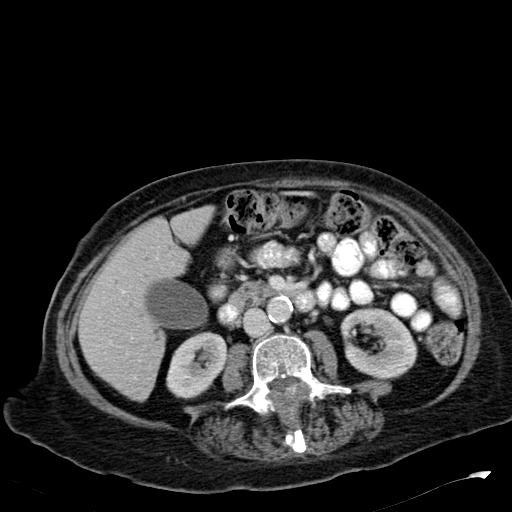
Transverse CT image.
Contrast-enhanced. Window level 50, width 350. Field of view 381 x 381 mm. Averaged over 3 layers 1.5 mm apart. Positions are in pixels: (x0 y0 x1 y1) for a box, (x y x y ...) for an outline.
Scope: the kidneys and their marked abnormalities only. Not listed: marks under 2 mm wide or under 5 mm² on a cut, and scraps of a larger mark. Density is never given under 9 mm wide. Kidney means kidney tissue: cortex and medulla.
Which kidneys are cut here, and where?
Right kidney (165 330 229 400); the slice crosses its lower pole. Left kidney tissue: (339 307 419 381).
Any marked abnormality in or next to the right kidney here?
Yes. Right renal focal lesion, at (172 352 177 357); under 5 mm on this cut.
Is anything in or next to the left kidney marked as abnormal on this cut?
No. No focal lesion is recorded in the left kidney on this cut.